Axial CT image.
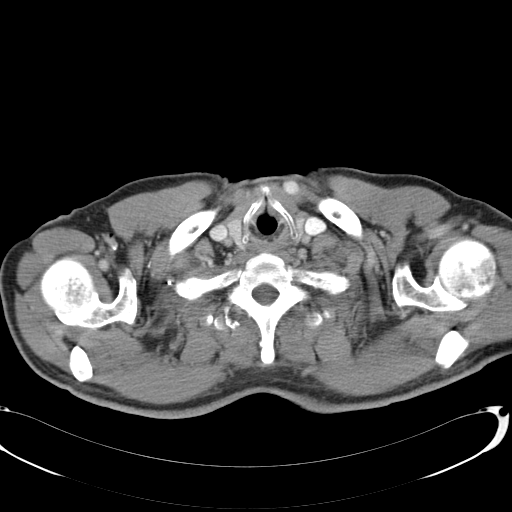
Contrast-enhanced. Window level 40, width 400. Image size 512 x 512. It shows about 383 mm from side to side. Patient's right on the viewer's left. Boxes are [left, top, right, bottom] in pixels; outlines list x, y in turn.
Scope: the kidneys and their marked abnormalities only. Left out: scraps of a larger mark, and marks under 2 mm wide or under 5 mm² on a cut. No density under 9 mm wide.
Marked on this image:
No kidney is on this slice, which lies roughly 30 cm above the level of the kidneys.